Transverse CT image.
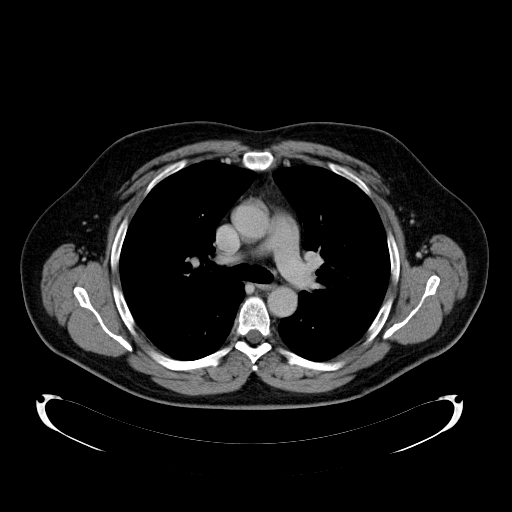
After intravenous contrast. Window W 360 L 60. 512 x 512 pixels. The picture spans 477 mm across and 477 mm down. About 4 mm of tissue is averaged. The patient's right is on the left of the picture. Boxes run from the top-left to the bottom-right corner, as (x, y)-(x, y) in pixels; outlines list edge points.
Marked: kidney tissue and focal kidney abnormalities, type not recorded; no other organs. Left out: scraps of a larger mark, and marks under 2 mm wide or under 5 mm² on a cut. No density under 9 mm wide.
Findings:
The slice lies above the level of the kidneys, by roughly 17 cm; no kidney tissue is cut.